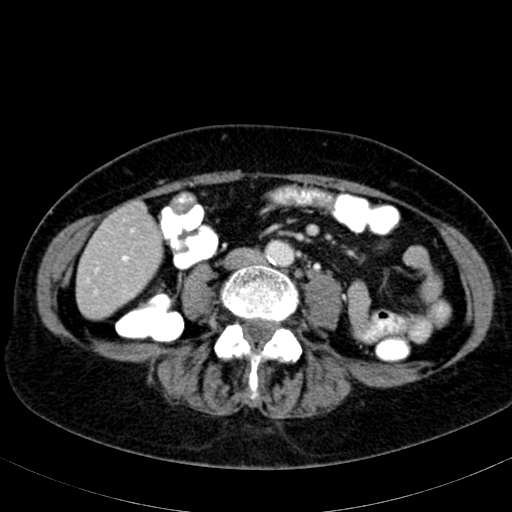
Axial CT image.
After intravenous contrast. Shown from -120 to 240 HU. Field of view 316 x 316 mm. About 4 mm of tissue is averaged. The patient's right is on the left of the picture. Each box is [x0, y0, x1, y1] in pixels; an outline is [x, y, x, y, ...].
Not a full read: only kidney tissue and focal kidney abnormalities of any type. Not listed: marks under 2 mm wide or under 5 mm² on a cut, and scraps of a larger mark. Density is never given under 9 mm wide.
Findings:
No kidney is on this slice, which lies roughly 3 cm below the level of the kidneys.